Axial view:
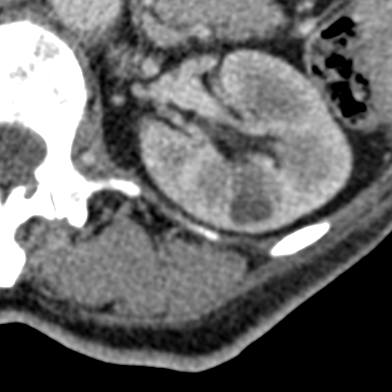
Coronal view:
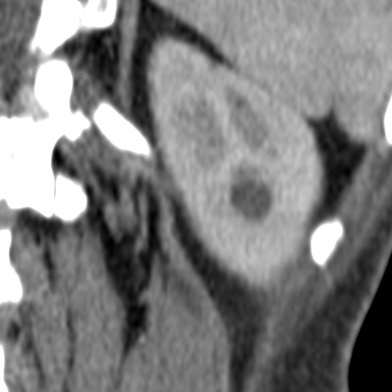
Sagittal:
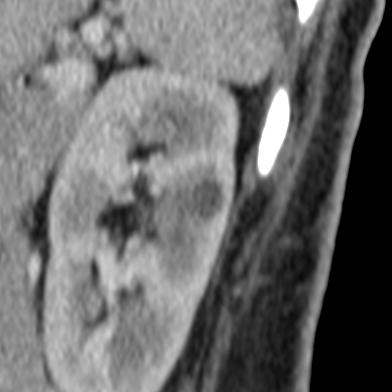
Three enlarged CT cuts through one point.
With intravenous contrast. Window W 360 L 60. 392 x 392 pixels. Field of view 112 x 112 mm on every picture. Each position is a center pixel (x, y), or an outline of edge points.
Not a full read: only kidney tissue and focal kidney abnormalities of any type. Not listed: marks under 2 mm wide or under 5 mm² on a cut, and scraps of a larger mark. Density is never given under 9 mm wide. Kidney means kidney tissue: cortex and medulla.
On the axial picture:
Left kidney tissue: outline (231, 52) (250, 52) (266, 60) (274, 60) (292, 69) (324, 104) (327, 112) (335, 121) (335, 126) (348, 142) (348, 179) (321, 203) (307, 209) (299, 217) (258, 233) (249, 233) (244, 230) (244, 226) (250, 222) (263, 222) (273, 212) (270, 200) (257, 187) (243, 187) (235, 192) (230, 202) (230, 215) (237, 225) (236, 228) (212, 225) (198, 217) (193, 217) (182, 206) (179, 206) (151, 173) (143, 167) (140, 159) (140, 134) (152, 120) (162, 120) (167, 125) (181, 130) (189, 136) (202, 136) (208, 150) (213, 155) (218, 155) (235, 163) (252, 158) (260, 160) (272, 154) (273, 149) (270, 145) (270, 137) (273, 134) (275, 124) (268, 117) (260, 114) (247, 104) (233, 106) (227, 102) (227, 97) (224, 94) (224, 83) (221, 78) (221, 61) (225, 55), cut through its interpolar region.
| Finding and side | Description | Size on this cut | Attenuation | Position |
|---|---|---|---|---|
| lesion, left kidney | posterior part | 12 mm | about 10 HU inside, close to water in density | outline (242, 187) (258, 187) (270, 199) (273, 205) (273, 213) (264, 222) (251, 222) (248, 225) (236, 225) (232, 221) (232, 218) (230, 216) (230, 201) (235, 191) |
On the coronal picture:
Left kidney tissue: outline (163, 42) (181, 42) (191, 52) (200, 54) (209, 60) (216, 68) (260, 86) (285, 106) (297, 112) (315, 138) (319, 157) (315, 189) (311, 198) (312, 204) (308, 209) (307, 226) (296, 251) (275, 274) (241, 274) (232, 265) (225, 262) (208, 246) (185, 201) (173, 183) (173, 178) (162, 151) (157, 113) (152, 99) (152, 76) (155, 67) (156, 46).
| Finding and side | Description | Size on this cut | Attenuation | Position |
|---|---|---|---|---|
| lesion, left kidney | - | 14 mm | - | outline (243, 174) (254, 175) (262, 183) (269, 186) (272, 192) (273, 204) (268, 214) (256, 222) (249, 221) (243, 217) (230, 205) (230, 188) (234, 182) (234, 177) |
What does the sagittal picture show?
Left kidney tissue: outline (132, 71) (169, 71) (206, 80) (232, 98) (236, 115) (234, 118) (233, 157) (230, 165) (233, 183) (231, 187) (232, 199) (227, 204) (227, 221) (212, 255) (206, 283) (201, 292) (195, 315) (187, 330) (187, 336) (171, 372) (158, 391) (65, 391) (54, 372) (45, 346) (44, 277) (49, 267) (47, 218) (52, 204) (52, 193) (59, 172) (62, 151) (95, 98) (107, 87).
| Finding and side | Description | Size on this cut | Attenuation | Position |
|---|---|---|---|---|
| lesion, left kidney | posterior interpolar region | 13 mm | - | outline (206, 175) (211, 176) (222, 187) (223, 204) (220, 210) (214, 216) (208, 221) (202, 222) (198, 219) (198, 215) (195, 212) (188, 210) (187, 199) (192, 192) (193, 188) (199, 184) (203, 177) |
The lesion at center (251, 206) (axial), center (251, 198) (coronal) and center (205, 198) (sagittal) is one and the same: left kidney, posterior interpolar region, transverse 12 mm, AP 11 mm, craniocaudal 14 mm.